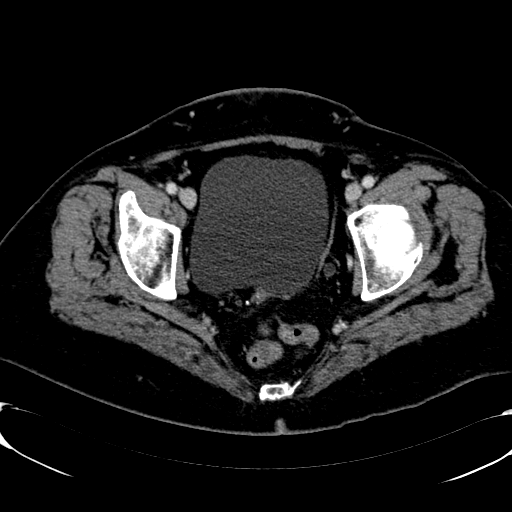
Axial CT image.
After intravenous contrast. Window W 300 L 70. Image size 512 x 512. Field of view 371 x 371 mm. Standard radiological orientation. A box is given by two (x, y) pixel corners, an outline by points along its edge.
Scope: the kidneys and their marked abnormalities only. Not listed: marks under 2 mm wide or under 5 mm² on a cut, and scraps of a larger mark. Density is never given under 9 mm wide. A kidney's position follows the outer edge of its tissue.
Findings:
The slice lies below the level of the kidneys, by roughly 14 cm; no kidney tissue is cut.